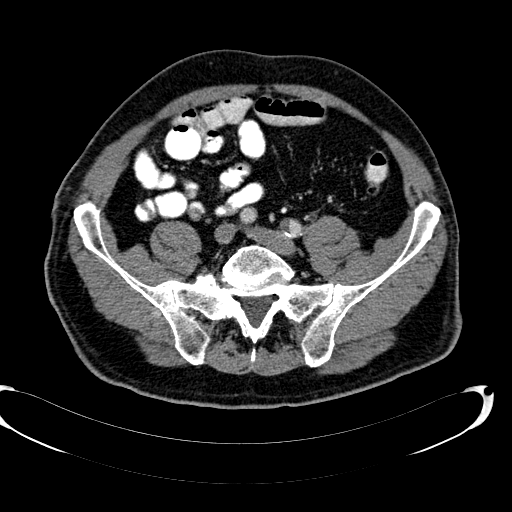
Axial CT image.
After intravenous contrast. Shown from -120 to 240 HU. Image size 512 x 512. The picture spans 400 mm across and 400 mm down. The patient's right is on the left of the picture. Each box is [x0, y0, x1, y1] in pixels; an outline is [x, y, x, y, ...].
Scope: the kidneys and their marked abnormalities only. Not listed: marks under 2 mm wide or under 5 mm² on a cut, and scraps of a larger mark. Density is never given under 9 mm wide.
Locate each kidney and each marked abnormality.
No kidney is on this slice, which lies roughly 6 cm below the level of the kidney.